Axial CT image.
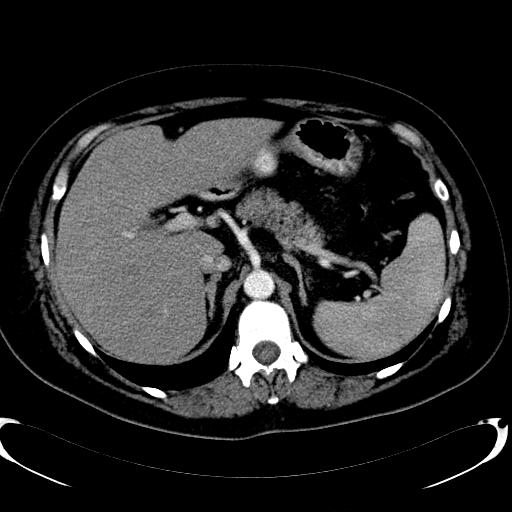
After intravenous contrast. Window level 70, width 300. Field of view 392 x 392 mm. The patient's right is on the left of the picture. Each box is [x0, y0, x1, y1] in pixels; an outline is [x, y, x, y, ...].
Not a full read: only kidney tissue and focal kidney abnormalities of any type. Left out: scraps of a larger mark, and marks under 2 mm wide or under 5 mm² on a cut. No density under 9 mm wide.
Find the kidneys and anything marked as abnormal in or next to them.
This slice is less than 3 cm above the level of the kidneys and shows no kidney.